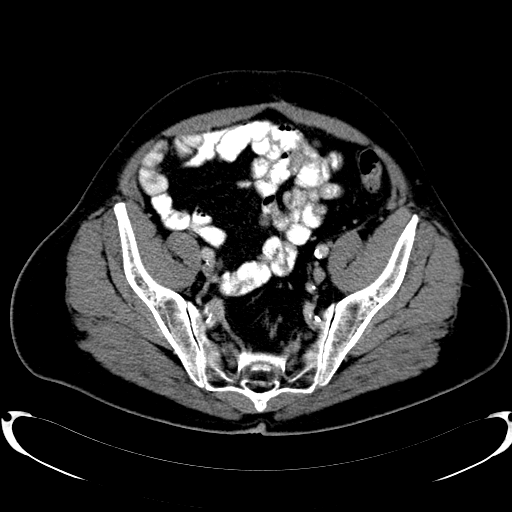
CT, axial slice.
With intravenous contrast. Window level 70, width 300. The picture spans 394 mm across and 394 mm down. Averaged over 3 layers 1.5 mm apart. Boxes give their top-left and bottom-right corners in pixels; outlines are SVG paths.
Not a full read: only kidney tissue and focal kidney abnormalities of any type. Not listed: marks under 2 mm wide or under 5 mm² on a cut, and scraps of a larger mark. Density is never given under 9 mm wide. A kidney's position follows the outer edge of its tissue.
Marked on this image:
This slice is about 11 cm below the level of the kidneys and shows no kidney.